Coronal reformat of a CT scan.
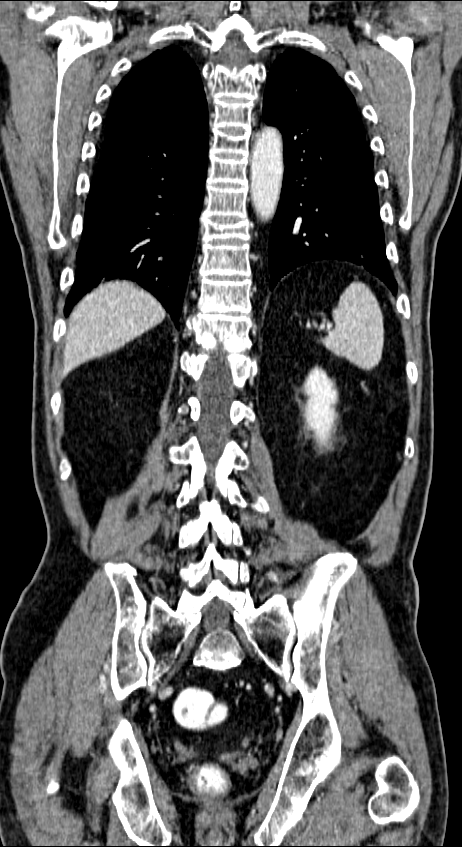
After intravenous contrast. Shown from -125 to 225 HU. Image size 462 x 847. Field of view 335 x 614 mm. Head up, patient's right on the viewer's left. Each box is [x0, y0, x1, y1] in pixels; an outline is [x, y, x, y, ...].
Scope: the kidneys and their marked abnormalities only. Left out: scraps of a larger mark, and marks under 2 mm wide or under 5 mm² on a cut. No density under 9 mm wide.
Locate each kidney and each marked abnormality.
The right kidney is not seen on this cut. Left kidney tissue: outline [316, 368, 324, 371, 327, 376, 331, 379, 338, 392, 338, 403, 336, 405, 336, 412, 338, 415, 338, 420, 336, 422, 335, 432, 332, 436, 331, 445, 329, 447, 321, 447, 317, 440, 314, 438, 314, 436, 307, 430, 306, 422, 304, 420, 304, 404, 307, 402, 307, 397, 304, 393, 304, 384, 311, 371].
No focal abnormality is marked in the left kidney on this image.